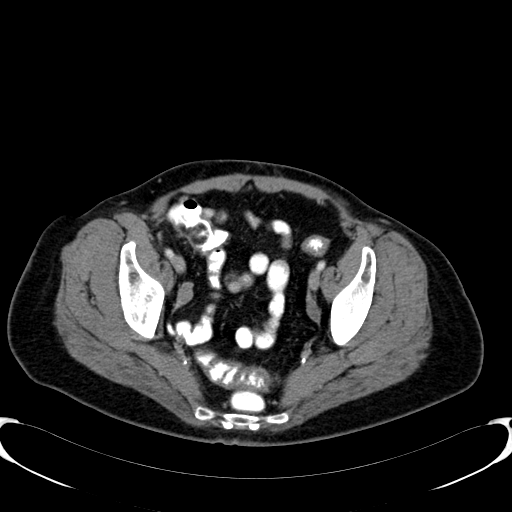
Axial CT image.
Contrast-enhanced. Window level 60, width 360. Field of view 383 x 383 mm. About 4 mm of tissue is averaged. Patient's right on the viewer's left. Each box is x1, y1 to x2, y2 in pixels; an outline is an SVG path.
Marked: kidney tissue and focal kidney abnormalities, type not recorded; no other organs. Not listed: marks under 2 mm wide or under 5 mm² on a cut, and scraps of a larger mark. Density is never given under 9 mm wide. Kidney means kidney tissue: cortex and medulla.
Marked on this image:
This slice is roughly 12 cm below the level of the kidneys and shows no kidney.